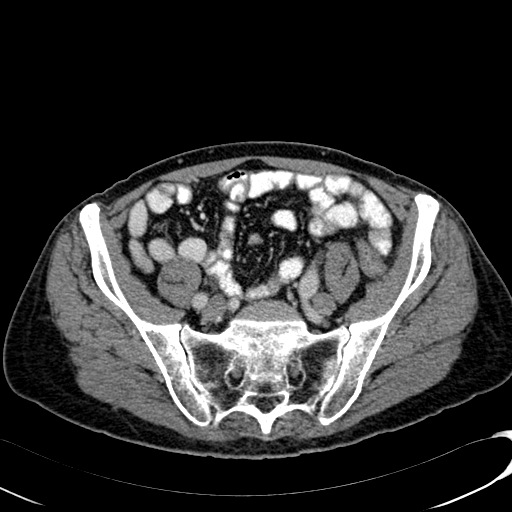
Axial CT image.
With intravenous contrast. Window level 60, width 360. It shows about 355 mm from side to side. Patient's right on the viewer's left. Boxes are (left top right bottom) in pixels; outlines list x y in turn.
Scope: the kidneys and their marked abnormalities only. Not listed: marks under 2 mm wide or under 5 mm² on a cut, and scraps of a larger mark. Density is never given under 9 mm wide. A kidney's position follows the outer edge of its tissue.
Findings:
The slice lies below the level of the kidneys, by roughly 8 cm; no kidney tissue is cut.